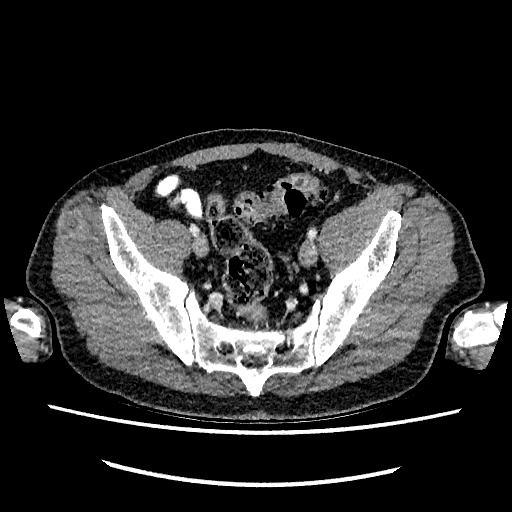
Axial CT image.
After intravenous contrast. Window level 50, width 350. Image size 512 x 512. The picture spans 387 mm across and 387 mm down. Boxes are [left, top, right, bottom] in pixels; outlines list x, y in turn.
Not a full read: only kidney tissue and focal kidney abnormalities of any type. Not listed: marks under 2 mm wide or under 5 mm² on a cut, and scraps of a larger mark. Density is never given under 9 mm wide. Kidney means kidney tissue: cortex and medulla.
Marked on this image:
No kidney is on this slice, which lies about 12 cm below the level of the kidney.